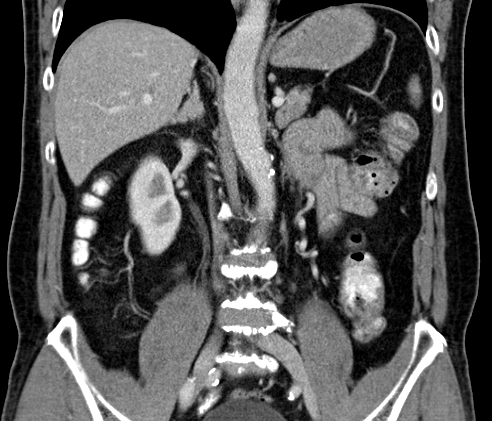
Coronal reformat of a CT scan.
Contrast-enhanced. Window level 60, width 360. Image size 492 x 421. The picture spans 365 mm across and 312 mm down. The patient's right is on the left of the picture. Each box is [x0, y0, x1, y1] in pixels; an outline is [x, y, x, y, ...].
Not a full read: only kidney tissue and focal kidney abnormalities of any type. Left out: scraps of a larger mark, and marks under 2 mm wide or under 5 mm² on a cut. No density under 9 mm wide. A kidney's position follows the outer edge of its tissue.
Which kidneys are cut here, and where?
The right renal parenchyma is at [129, 156, 183, 255]. The left kidney is not seen on this cut.
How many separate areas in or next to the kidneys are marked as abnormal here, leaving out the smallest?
None.
No focal abnormality is marked in the right kidney on this image.